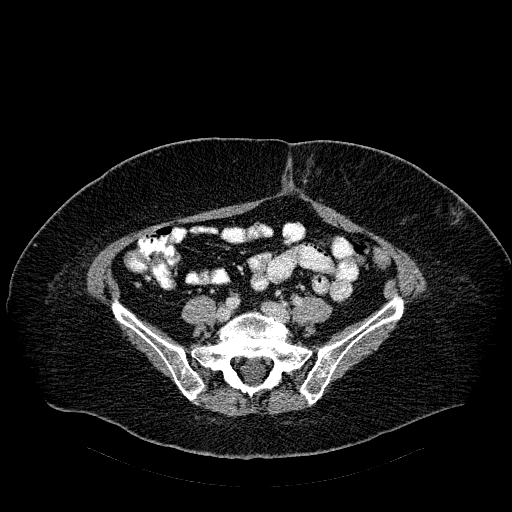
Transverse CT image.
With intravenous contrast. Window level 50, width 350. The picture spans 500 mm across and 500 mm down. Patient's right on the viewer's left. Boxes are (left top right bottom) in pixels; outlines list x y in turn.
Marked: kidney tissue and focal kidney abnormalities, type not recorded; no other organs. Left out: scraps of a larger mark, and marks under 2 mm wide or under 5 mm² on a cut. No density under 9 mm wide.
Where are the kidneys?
This slice is about 8 cm below the level of the kidneys and shows no kidney.
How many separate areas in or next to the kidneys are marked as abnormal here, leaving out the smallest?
None.